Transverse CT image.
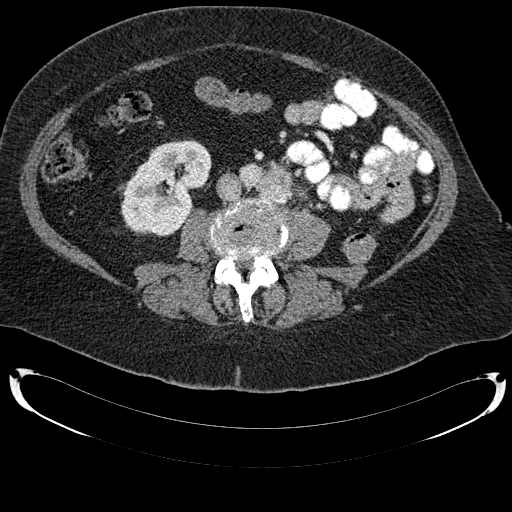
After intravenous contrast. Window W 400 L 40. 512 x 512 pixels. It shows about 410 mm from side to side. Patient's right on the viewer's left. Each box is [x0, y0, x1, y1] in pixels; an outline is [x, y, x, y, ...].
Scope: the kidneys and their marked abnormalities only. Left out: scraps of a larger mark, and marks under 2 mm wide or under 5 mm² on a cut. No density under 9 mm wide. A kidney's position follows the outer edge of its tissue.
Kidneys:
The right renal parenchyma is at [121, 140, 213, 236]. The left renal fossa holds no kidney.
No focal abnormality is recorded in the right kidney on this cut.